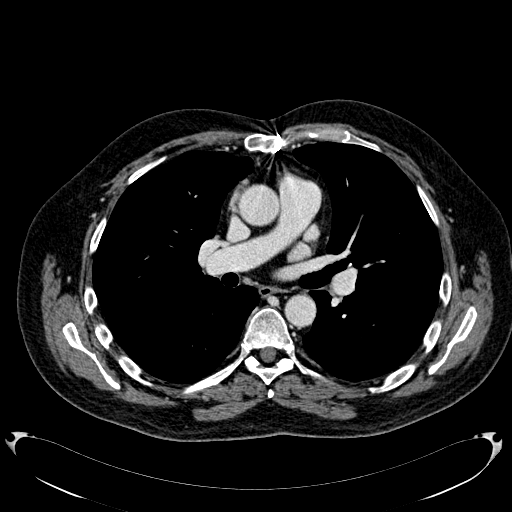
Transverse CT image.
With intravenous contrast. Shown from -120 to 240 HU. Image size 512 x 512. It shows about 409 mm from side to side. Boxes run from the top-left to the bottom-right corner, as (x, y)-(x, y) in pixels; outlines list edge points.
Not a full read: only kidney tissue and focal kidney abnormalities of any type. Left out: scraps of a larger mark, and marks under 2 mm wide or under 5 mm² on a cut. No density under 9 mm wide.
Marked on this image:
No kidney is on this slice, which lies roughly 12 cm above the level of the kidneys.